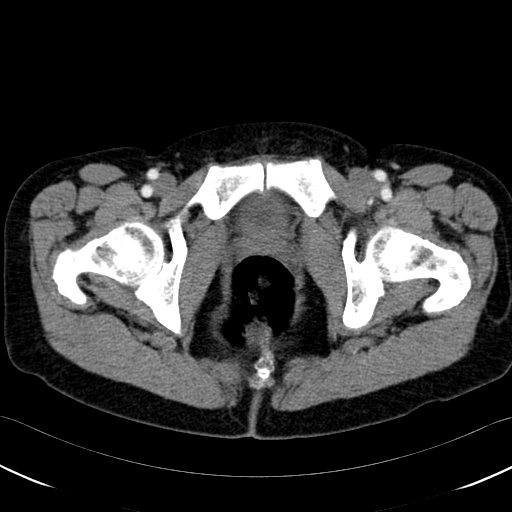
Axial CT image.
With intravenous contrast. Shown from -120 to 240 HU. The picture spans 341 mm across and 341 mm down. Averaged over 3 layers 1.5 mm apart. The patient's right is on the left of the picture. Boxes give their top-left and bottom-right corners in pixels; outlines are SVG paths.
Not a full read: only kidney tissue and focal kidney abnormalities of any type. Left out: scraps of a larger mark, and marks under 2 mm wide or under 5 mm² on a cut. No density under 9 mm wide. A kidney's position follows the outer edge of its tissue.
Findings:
This slice is roughly 20 cm below the level of the kidneys and shows no kidney.